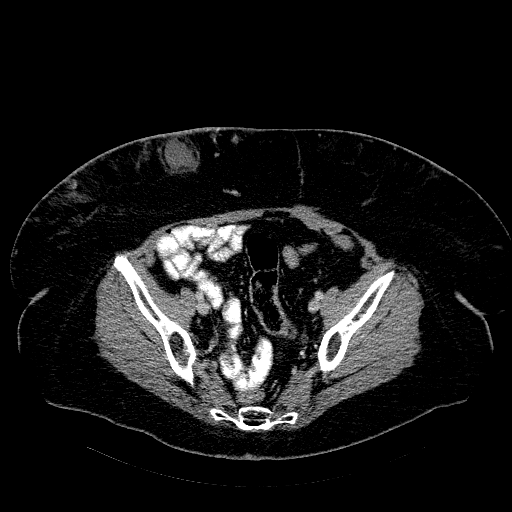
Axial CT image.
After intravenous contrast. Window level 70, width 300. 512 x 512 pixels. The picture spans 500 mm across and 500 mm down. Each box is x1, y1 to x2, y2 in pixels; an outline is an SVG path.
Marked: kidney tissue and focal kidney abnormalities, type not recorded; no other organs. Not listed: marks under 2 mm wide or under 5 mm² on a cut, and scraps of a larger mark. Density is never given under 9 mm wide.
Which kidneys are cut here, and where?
This slice is about 14 cm below the level of the kidneys and shows no kidney.
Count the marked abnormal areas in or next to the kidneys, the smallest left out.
None.